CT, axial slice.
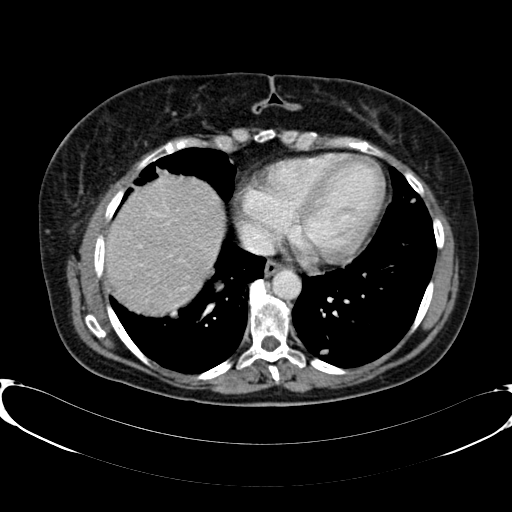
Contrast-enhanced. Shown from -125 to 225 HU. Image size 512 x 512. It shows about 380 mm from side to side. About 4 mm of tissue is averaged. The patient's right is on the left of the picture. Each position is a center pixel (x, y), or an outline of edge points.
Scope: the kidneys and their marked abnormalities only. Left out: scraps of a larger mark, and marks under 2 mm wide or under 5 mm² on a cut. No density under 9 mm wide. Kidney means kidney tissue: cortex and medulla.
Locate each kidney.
This slice is about 5 cm above the level of the kidneys and shows no kidney.
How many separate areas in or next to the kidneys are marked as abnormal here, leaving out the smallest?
None.